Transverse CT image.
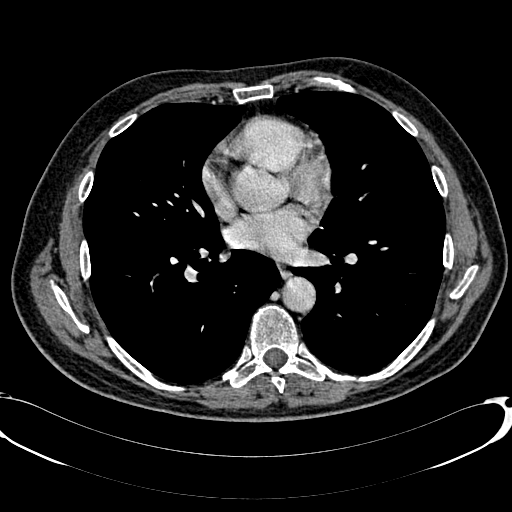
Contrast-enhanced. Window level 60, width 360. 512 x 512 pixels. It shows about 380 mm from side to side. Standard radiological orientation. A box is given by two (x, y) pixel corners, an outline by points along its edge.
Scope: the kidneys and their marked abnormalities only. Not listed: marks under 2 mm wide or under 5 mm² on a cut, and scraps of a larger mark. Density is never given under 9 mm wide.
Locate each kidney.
The slice lies above the level of the kidneys, by roughly 10 cm; no kidney tissue is cut.
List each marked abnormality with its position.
None.